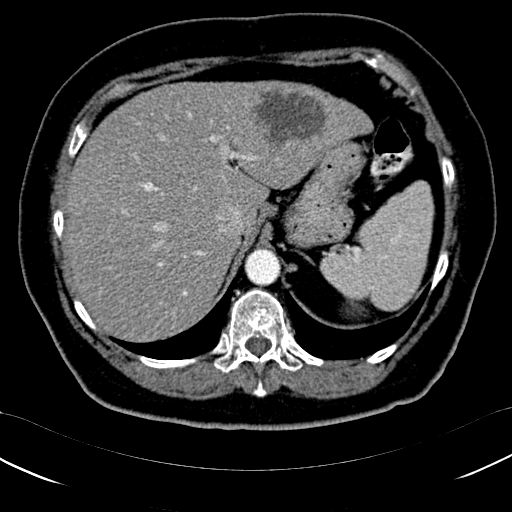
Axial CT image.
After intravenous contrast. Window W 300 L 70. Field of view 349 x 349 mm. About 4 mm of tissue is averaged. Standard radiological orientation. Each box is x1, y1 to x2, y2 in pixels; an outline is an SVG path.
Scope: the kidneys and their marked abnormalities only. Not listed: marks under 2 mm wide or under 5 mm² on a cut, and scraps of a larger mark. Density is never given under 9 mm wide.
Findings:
The right kidney is not seen on this cut. No left kidney tissue is outlined on this cut, only the abnormality.
- Abnormality of the left kidney, 19 by 15 mm, outline M348 298H352L355 301L358 302L364 303L368 307L369 310L368 315L365 318L359 320H349L344 318L341 314V307L344 301Z.